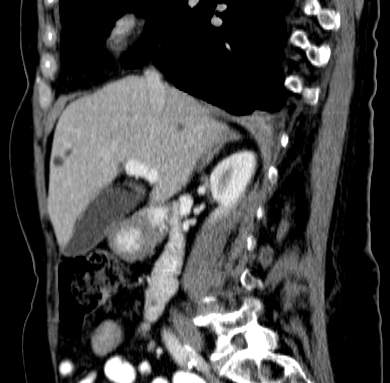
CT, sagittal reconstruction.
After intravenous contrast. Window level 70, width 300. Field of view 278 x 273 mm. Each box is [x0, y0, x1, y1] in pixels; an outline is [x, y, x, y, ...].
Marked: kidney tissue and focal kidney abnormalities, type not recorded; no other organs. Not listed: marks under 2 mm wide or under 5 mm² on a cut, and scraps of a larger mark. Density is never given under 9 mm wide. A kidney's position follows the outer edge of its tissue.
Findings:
The right renal parenchyma is at [208, 150, 257, 219].
No focal abnormality is marked in the right kidney on this image.